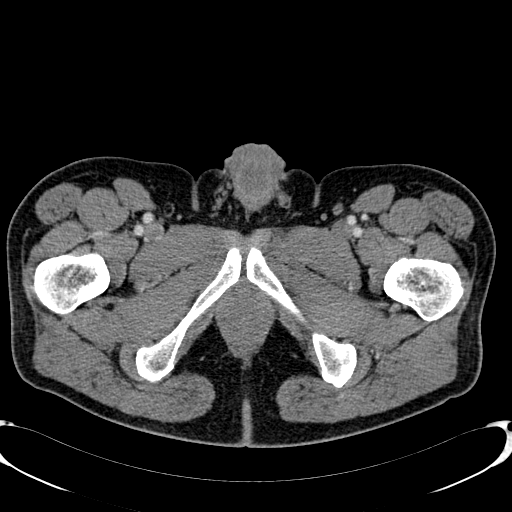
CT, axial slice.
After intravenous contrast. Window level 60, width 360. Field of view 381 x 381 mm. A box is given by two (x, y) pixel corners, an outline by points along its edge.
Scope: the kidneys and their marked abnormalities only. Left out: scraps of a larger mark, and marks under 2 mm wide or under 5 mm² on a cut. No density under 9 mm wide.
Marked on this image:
This slice is roughly 25 cm below the level of the kidneys and shows no kidney.